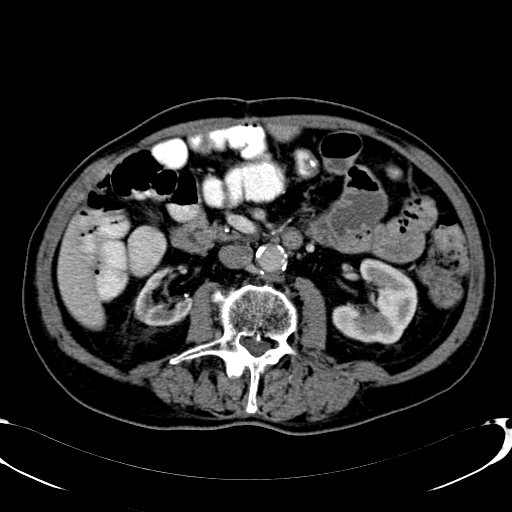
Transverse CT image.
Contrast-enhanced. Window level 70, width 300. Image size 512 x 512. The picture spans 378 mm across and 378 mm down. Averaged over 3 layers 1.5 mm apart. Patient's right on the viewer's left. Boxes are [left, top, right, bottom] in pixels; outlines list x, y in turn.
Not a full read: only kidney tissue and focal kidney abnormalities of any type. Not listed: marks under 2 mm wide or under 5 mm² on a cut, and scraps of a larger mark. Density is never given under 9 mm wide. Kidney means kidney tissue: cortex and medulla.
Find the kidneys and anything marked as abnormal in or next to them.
Right kidney tissue: outline [167, 267, 170, 268, 170, 272, 164, 282, 152, 295, 153, 300, 167, 309, 176, 307, 187, 298, 190, 300, 192, 298, 192, 304, 189, 312, 178, 321, 165, 326, 150, 326, 147, 323, 143, 322, 146, 318, 145, 312, 143, 311, 139, 316, 135, 314, 136, 301, 147, 281, 154, 272, 161, 273], at the level of its interpolar region. The left renal parenchyma is at [330, 257, 419, 346], cut through its interpolar region.
Right renal lesion, at [136, 310, 147, 322]; seen only at its margin on this cut.
Right renal lesion, at [156, 266, 166, 274]; only its edge is cut here.
The left kidney shows no marked lesion here.